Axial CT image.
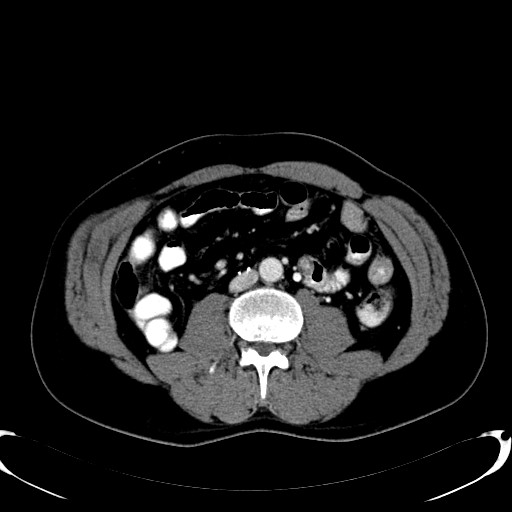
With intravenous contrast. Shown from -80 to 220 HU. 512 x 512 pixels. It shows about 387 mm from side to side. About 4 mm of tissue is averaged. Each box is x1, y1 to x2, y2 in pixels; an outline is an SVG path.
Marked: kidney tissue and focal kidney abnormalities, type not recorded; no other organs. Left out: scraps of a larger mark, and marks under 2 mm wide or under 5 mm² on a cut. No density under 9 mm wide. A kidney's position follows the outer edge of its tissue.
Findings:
The slice lies below the level of the kidney, by roughly 3 cm; no kidney tissue is cut.